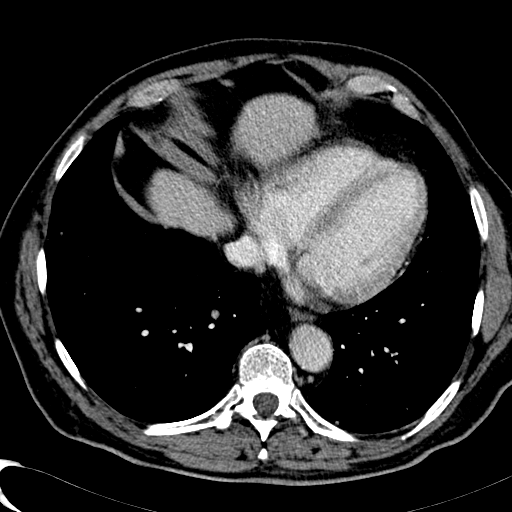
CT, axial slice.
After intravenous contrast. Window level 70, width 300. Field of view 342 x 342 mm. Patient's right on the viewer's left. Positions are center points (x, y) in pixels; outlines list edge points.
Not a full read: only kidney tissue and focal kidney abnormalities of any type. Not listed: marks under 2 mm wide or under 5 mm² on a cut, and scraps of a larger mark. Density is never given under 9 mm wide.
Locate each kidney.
The slice lies above the level of the kidneys, by about 8 cm; no kidney tissue is cut.
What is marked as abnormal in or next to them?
None.